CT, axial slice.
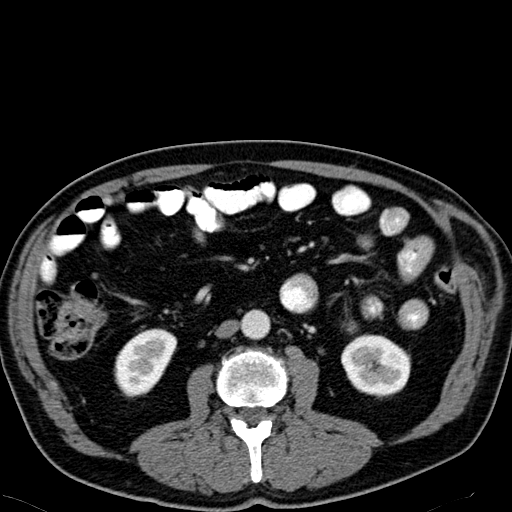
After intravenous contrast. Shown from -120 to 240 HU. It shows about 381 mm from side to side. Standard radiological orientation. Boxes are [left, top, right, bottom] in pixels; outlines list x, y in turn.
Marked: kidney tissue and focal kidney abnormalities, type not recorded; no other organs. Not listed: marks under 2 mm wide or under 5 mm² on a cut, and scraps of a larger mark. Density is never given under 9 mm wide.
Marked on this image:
The right renal parenchyma is at [114, 327, 179, 398], cut through its lower third. The left renal parenchyma is at [339, 333, 412, 398], cut through its lower third.
No focal abnormality is marked in either kidney on this image.